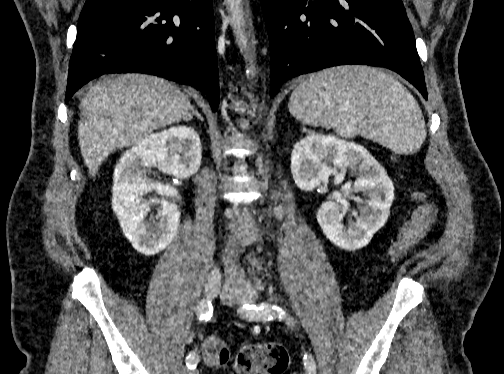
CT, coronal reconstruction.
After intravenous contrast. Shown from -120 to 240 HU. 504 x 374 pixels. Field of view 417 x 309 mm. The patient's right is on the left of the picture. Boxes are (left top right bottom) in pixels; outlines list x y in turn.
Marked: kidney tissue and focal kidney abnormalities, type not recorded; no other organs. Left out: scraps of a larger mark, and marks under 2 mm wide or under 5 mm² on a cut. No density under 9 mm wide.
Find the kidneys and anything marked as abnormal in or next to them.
Right kidney tissue: outline (174 127 190 128 197 133 200 138 201 145 200 164 199 168 188 177 178 177 168 173 157 166 150 170 146 174 146 177 164 183 152 190 144 190 142 193 142 200 149 209 150 215 154 218 155 217 161 203 169 201 177 204 180 207 180 218 171 243 165 249 157 254 144 255 137 251 128 241 114 211 112 203 114 171 121 156 140 140 147 136 155 135). Left kidney tissue: outline (312 133 331 136 364 146 372 156 382 164 394 185 394 201 390 208 388 221 381 230 373 236 372 240 368 245 358 251 346 251 335 245 325 235 317 220 317 213 322 204 327 201 335 201 340 202 345 206 345 216 343 219 343 222 345 225 356 221 356 217 361 213 361 209 366 205 367 201 367 198 362 193 357 192 353 189 357 174 351 169 341 170 325 182 323 182 317 188 311 191 306 191 298 186 292 173 291 158 293 149 302 139).
No lesion is recorded in either kidney on this cut.